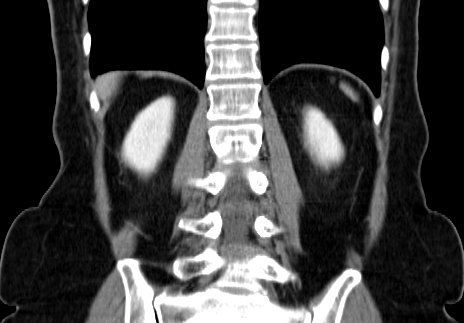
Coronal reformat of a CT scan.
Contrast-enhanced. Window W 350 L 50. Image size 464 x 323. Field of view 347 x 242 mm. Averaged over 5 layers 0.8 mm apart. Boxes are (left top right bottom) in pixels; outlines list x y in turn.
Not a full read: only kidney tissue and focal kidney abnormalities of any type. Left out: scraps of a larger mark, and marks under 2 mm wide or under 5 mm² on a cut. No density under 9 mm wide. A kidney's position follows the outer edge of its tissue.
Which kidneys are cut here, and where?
Right kidney tissue: (120 94 176 179). Left kidney (302 104 345 168).
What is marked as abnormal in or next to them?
No focal abnormality is marked in the right kidney on this image.